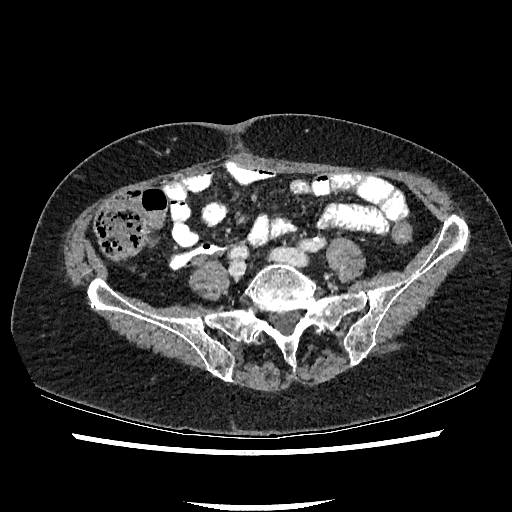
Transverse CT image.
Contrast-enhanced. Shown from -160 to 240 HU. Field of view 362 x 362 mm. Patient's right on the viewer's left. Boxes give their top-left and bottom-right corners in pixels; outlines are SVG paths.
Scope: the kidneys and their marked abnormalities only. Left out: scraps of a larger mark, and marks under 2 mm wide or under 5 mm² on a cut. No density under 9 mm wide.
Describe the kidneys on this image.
The slice lies below the level of the kidneys, by roughly 4 cm; no kidney tissue is cut.